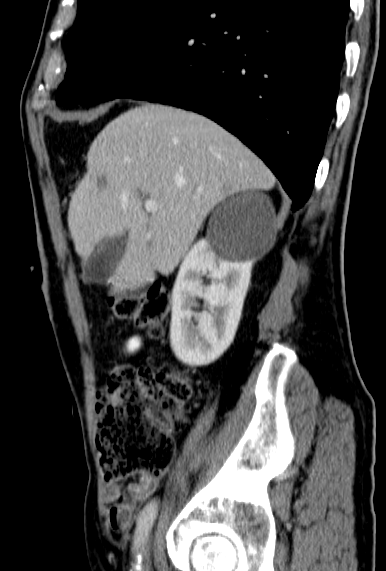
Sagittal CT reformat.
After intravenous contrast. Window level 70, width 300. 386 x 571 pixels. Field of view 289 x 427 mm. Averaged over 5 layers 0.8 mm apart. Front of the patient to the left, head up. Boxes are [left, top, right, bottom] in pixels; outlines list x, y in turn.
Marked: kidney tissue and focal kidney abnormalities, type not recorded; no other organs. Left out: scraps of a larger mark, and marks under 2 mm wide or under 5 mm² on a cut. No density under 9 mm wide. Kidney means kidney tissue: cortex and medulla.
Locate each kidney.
Right kidney tissue: outline [205, 238, 209, 241, 215, 253, 222, 259, 228, 259, 235, 262, 243, 262, 254, 259, 257, 260, 252, 267, 248, 292, 244, 299, 240, 321, 237, 326, 232, 344, 215, 361, 208, 365, 192, 368, 181, 362, 176, 357, 172, 349, 170, 337, 172, 309, 170, 299, 177, 274, 185, 256, 198, 241].
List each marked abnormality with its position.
Focal lesion of the right kidney, posterior upper pole, 60 mm, outline [249, 188, 258, 188, 264, 191, 264, 193, 268, 196, 272, 204, 272, 211, 277, 222, 273, 244, 258, 259, 244, 262, 234, 262, 227, 259, 221, 259, 214, 253, 206, 238, 211, 211, 214, 205, 217, 204, 219, 201, 223, 200, 227, 195]; average density 35 HU, hypodense to the adjacent parenchyma (135 HU).